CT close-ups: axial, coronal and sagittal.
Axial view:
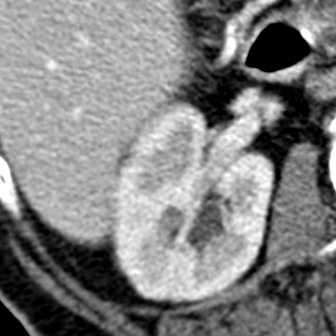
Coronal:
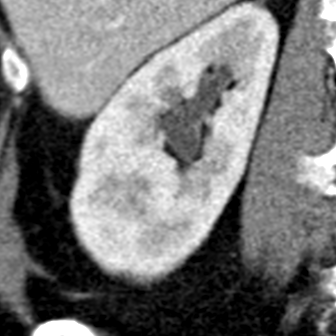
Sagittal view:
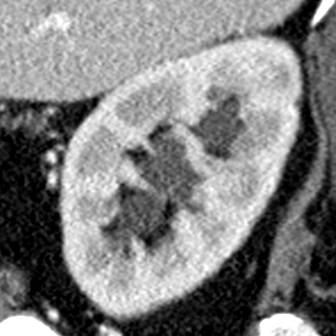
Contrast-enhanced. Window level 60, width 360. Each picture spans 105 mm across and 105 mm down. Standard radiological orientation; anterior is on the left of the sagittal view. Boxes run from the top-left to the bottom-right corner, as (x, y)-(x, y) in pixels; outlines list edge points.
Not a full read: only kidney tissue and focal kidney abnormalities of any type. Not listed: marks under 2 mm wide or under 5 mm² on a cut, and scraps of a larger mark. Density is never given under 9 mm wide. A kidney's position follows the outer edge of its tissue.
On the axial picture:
The right renal parenchyma is at (110, 99)-(278, 305).
The right kidney has an abnormality of 8 x 8 mm, at (157, 204)-(187, 232).
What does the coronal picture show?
The right renal parenchyma is at (66, 0)-(283, 283).
8 x 6 mm abnormality of the right kidney, at (158, 84)-(187, 107).
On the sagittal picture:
Right kidney (57, 35)-(305, 324).
Abnormality of the right kidney, 8 x 6 mm, at (204, 83)-(233, 107).
The abnormality at (157, 204)-(187, 232) (axial), (158, 84)-(187, 107) (coronal) and (204, 83)-(233, 107) (sagittal) is one and the same: right kidney, at the junction of the interpolar region and upper pole, 8 x 8 x 6 mm (transverse x AP x craniocaudal).